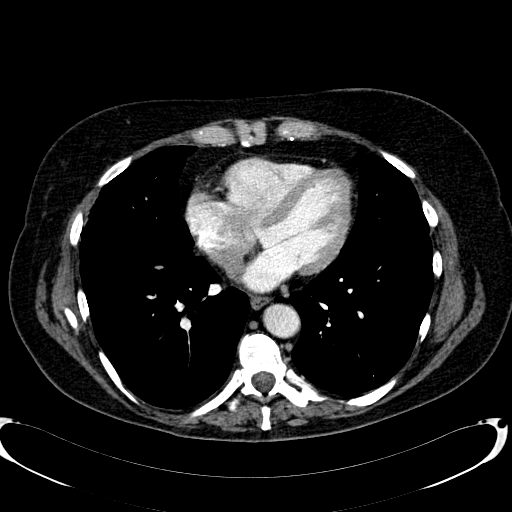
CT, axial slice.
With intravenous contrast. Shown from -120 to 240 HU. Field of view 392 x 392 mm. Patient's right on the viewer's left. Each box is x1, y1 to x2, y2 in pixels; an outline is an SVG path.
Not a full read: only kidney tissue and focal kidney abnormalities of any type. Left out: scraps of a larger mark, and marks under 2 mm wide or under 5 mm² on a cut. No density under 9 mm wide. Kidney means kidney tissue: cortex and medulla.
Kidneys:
The slice lies above the level of the kidneys, by about 11 cm; no kidney tissue is cut.